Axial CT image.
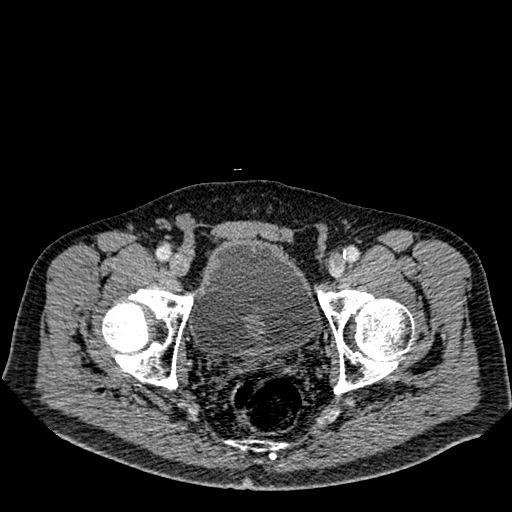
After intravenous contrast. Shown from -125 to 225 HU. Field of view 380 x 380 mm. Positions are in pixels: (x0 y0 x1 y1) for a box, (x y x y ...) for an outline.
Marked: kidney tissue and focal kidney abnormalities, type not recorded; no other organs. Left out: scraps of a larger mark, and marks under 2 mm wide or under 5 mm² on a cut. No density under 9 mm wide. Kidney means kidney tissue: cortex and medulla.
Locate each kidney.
The slice lies below the level of the kidney, by roughly 15 cm; no kidney tissue is cut.
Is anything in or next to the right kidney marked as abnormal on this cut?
No.
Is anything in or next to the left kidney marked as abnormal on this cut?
No.